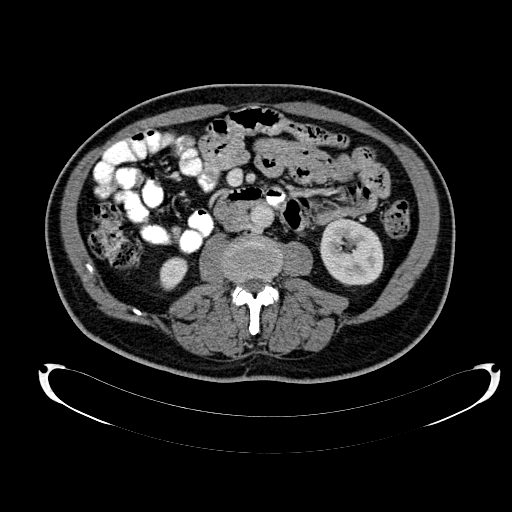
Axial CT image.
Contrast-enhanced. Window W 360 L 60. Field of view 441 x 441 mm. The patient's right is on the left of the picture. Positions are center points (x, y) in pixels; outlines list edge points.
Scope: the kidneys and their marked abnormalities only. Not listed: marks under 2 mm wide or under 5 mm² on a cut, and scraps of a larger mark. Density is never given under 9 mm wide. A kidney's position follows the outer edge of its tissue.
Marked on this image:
Right kidney tissue: outline (173, 258) (185, 259) (187, 261) (188, 266) (187, 272) (183, 276) (182, 280) (174, 288) (166, 289) (161, 286) (160, 271) (161, 267) (163, 266) (165, 262) (167, 260), cut through its lower pole. Left kidney tissue: outline (341, 219) (352, 219) (353, 221) (366, 226) (367, 228) (372, 230) (381, 241) (383, 250) (382, 272) (377, 279) (372, 283) (346, 284) (337, 280) (327, 271) (322, 258) (322, 254) (320, 253) (320, 243) (322, 242) (326, 226).
No focal abnormality is marked in either kidney on this image.